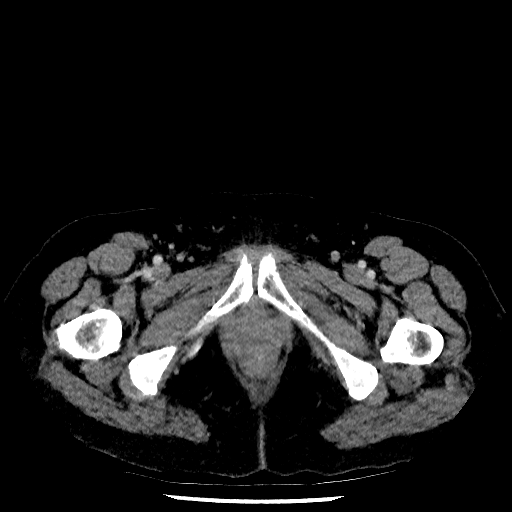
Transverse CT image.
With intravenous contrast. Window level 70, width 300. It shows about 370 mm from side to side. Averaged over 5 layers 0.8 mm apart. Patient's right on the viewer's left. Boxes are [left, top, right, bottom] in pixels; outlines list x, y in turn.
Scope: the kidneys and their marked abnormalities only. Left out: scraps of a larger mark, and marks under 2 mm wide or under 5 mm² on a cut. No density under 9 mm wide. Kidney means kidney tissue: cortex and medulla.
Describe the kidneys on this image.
This slice is about 19 cm below the level of the kidneys and shows no kidney.